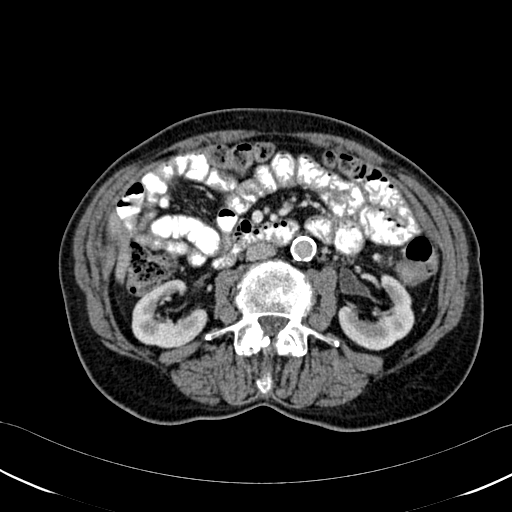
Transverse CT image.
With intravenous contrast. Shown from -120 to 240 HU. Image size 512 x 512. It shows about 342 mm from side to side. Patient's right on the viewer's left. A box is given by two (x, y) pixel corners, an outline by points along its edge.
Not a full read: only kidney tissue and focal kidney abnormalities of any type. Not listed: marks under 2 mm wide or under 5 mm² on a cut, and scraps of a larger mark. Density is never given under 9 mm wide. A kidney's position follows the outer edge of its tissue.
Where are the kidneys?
Right kidney tissue: (130, 279)-(207, 351). Left kidney (336, 275)-(417, 352), cut through its interpolar region.
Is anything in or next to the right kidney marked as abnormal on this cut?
No. No lesion is recorded in the right kidney on this cut.
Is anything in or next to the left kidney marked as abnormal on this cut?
None to list on this cut.